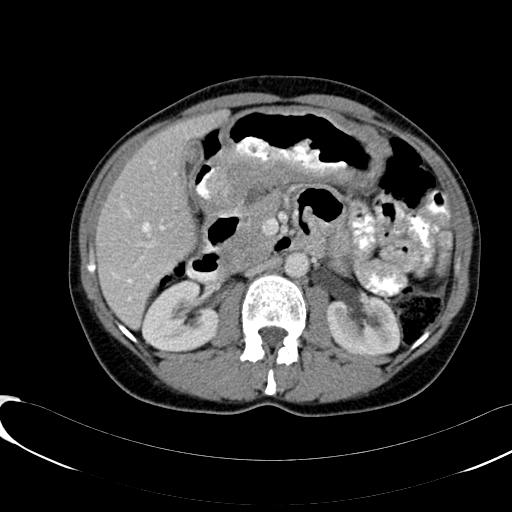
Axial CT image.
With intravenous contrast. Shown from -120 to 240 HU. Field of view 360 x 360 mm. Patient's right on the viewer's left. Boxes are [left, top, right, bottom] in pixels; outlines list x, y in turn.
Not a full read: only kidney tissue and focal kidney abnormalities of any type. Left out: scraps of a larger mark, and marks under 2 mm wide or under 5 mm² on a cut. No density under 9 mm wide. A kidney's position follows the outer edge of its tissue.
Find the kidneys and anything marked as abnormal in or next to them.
Right kidney [140, 278, 220, 353], cut through its interpolar region. Left kidney [325, 295, 402, 358].
No focal abnormality is marked in either kidney on this image.